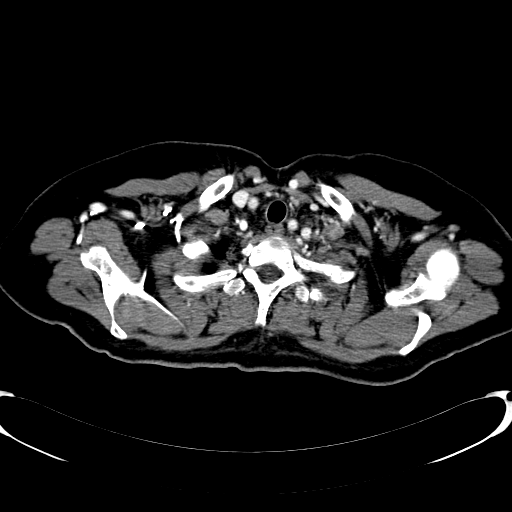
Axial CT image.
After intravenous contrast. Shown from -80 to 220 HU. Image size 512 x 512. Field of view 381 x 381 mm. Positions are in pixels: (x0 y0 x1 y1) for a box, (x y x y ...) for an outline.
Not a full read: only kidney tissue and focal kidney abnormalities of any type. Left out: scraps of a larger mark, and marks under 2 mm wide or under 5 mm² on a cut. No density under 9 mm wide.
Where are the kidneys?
The slice lies above the level of the kidneys, by about 20 cm; no kidney tissue is cut.
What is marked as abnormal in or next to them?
None.